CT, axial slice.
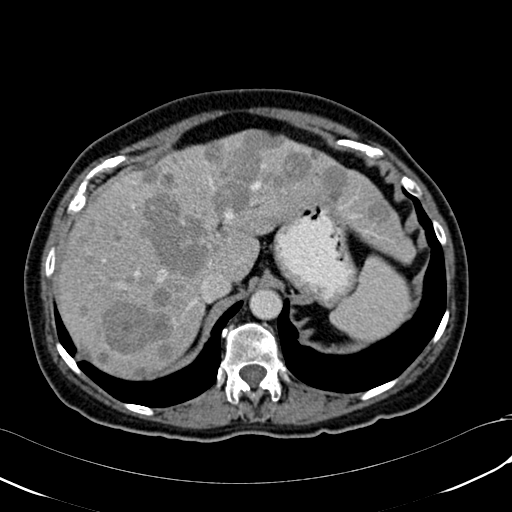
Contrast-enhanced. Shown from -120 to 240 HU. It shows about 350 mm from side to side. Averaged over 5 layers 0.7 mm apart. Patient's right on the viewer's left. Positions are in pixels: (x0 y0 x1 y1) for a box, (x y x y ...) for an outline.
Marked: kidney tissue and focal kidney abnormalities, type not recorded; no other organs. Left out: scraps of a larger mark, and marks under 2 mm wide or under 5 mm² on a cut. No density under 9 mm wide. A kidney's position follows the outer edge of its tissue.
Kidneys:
This slice is less than 3 cm above the level of the kidneys and shows no kidney.